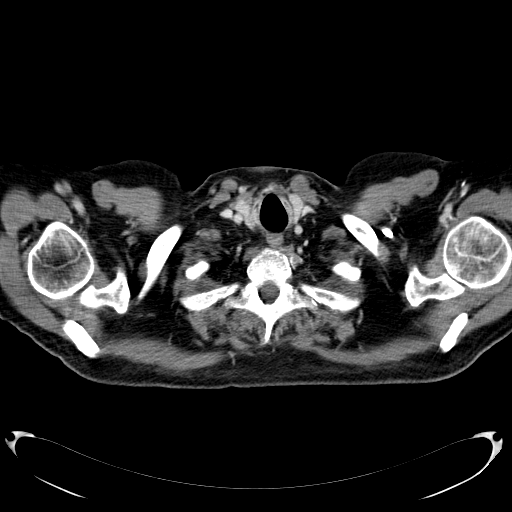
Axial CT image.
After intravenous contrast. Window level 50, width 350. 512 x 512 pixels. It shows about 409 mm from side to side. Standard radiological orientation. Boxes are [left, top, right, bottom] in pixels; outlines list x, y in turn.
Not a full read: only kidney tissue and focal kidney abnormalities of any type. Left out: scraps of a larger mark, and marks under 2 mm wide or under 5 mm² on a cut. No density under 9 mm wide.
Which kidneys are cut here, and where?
This slice is roughly 25 cm above the level of the kidneys and shows no kidney.
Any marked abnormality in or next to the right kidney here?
No.
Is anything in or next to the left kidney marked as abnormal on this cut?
No.